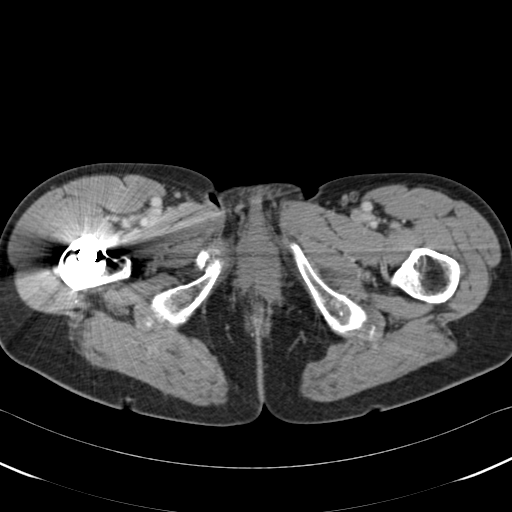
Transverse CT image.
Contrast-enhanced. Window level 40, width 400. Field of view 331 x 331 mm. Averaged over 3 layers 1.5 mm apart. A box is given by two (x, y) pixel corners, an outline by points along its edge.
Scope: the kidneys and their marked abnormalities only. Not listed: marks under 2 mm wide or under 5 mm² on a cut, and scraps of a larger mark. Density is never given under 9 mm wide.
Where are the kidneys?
This slice is roughly 16 cm below the level of the kidneys and shows no kidney.
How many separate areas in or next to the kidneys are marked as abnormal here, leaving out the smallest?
None.